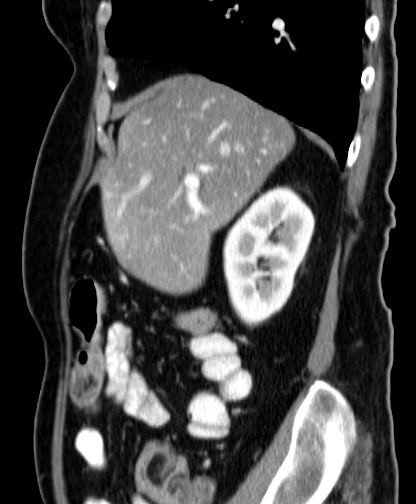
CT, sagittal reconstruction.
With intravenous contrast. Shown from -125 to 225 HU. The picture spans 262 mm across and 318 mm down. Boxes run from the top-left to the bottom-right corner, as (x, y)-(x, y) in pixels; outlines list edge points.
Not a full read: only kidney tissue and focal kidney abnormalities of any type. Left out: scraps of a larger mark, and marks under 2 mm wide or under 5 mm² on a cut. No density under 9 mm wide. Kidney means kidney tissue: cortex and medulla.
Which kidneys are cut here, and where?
Right kidney tissue: outline (279, 188) (287, 188) (291, 190) (312, 212) (315, 220) (313, 235) (310, 239) (307, 250) (292, 279) (291, 292) (281, 308) (278, 311) (273, 312) (263, 320) (257, 322) (249, 322) (239, 315) (229, 291) (224, 261) (225, 243) (227, 236) (242, 217) (264, 195) (272, 190).
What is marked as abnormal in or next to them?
The right kidney shows no marked focal abnormality here.